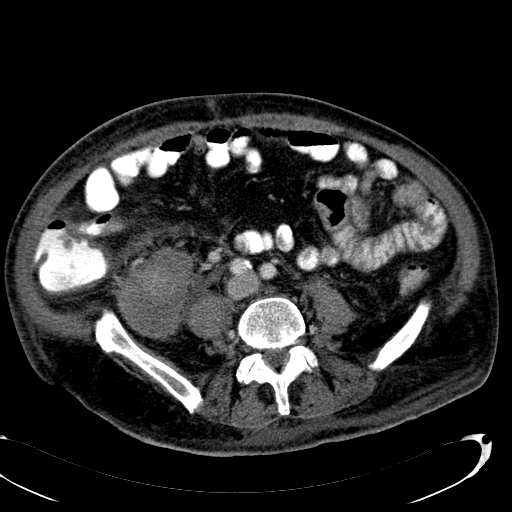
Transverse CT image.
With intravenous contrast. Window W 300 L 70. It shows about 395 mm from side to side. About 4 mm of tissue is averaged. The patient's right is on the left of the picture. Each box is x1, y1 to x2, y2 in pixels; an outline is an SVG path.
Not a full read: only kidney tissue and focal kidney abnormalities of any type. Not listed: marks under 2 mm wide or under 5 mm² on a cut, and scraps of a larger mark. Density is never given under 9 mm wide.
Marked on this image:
On the right, this cut meets only the lesion; it joins the kidney tissue on other slices. No left kidney on this image.
73 by 58 mm lesion of the right kidney, outline M173 247L184 249L192 256L194 264V277L192 284L187 292L185 300V318L183 322L171 338L154 339L134 330L127 324L115 301V292L123 277L130 269L153 252H157L164 248Z; attenuation near 40 HU.
The right kidney has a lesion of 35 by 8 mm, at x1=130 y1=227 x2=175 y2=249.